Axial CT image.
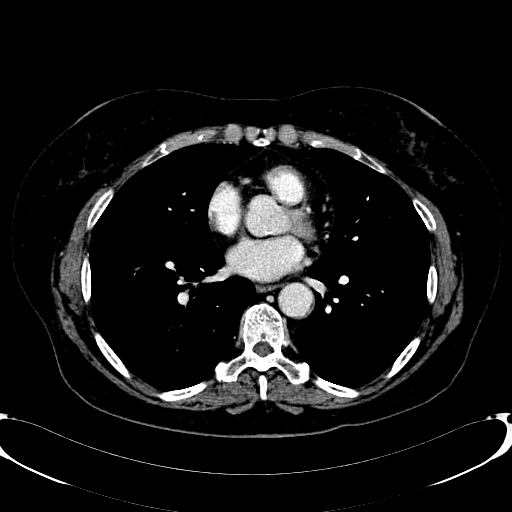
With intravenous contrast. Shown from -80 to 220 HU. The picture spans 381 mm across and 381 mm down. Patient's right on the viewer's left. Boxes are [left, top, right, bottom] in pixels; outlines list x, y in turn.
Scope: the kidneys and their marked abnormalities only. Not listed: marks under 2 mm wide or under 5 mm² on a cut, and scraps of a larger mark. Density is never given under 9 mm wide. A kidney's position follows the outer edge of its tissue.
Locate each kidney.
This slice is roughly 10 cm above the level of the kidney and shows no kidney.
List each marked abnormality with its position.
None.